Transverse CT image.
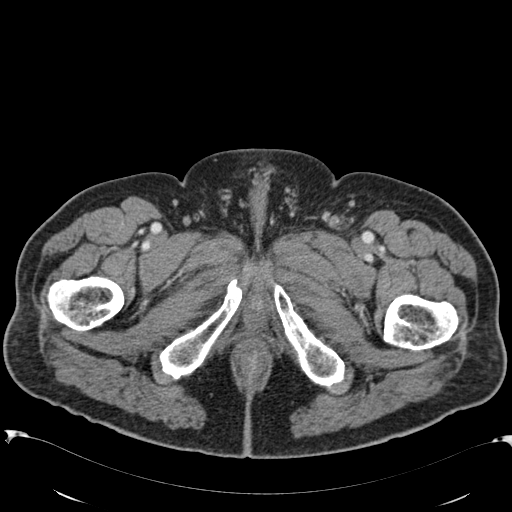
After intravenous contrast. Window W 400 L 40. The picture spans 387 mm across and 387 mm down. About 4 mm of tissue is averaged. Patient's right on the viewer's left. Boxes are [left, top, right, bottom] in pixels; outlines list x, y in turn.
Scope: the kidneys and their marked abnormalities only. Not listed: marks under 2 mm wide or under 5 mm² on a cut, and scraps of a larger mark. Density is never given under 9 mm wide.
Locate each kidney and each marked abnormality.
No kidney is on this slice, which lies roughly 23 cm below the level of the kidneys.